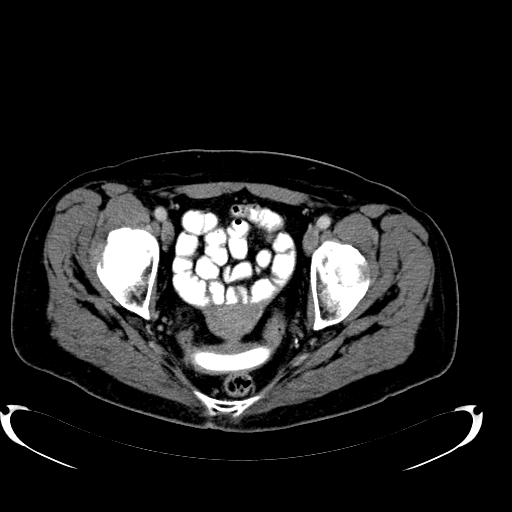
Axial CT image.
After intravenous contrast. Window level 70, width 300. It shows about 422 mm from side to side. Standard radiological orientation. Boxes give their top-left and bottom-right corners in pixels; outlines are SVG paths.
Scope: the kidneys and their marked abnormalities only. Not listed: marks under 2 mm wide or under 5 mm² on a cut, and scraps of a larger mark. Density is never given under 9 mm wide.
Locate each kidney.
No kidney is on this slice, which lies roughly 16 cm below the level of the kidneys.
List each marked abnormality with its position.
None.